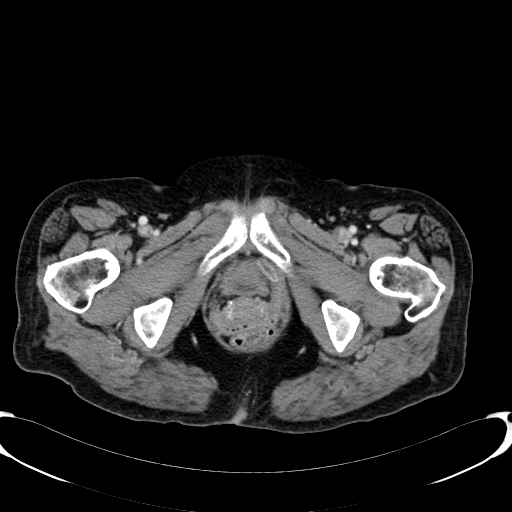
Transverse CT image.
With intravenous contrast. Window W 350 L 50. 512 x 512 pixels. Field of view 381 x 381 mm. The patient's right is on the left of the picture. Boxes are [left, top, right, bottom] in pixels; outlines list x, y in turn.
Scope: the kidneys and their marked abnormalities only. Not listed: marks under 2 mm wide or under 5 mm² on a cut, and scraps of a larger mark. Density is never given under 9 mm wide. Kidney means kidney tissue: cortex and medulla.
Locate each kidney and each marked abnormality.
The slice lies below the level of the kidney, by about 17 cm; no kidney tissue is cut.